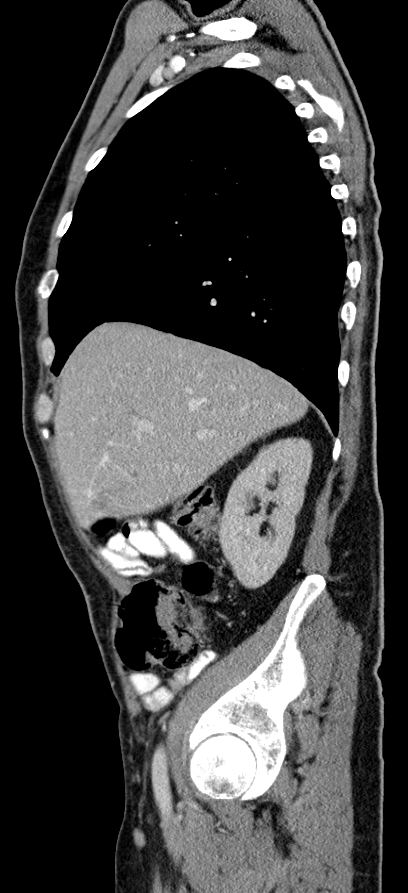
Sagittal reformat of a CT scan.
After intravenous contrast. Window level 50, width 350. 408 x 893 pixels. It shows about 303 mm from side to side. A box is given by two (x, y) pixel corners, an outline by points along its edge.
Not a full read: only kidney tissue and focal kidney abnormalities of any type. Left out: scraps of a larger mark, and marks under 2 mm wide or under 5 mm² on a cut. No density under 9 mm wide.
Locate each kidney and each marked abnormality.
Right kidney (218, 437)-(315, 590).
The right kidney shows no marked focal lesion here.